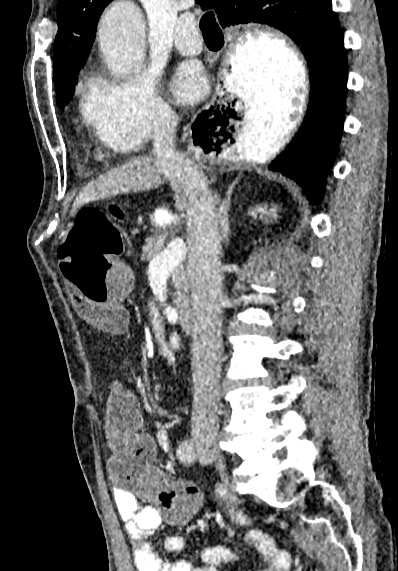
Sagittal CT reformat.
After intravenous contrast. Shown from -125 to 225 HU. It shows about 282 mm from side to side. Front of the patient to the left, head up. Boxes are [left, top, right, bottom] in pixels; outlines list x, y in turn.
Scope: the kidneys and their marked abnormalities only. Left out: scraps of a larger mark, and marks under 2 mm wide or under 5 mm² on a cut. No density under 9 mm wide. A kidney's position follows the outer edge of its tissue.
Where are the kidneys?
Right kidney [249, 203, 280, 224].
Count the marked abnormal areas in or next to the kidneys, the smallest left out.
None.
The right kidney shows no marked abnormality here.